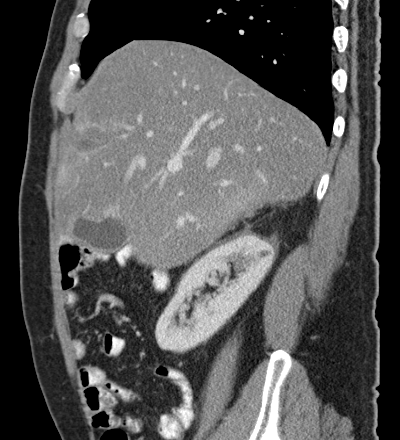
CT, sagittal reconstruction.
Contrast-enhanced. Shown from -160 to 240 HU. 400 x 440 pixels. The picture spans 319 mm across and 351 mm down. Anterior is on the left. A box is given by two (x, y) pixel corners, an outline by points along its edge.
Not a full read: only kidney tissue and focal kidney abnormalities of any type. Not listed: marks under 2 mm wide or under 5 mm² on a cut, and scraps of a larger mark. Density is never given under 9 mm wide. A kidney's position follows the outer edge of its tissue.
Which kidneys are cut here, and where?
Right kidney (154, 233)-(277, 355).
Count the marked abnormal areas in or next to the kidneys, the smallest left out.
None.
No focal abnormality is marked in the right kidney on this image.